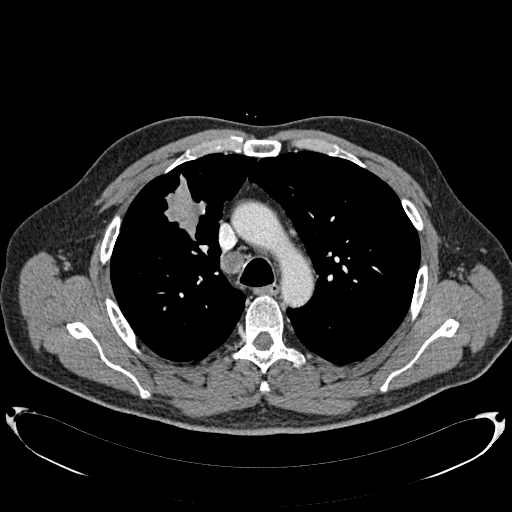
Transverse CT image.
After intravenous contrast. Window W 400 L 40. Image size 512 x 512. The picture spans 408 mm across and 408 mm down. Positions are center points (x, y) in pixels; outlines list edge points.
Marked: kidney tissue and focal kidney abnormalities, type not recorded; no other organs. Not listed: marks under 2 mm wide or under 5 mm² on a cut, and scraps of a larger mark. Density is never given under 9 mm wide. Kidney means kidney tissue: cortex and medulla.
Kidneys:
This slice is roughly 22 cm above the level of the kidneys and shows no kidney.